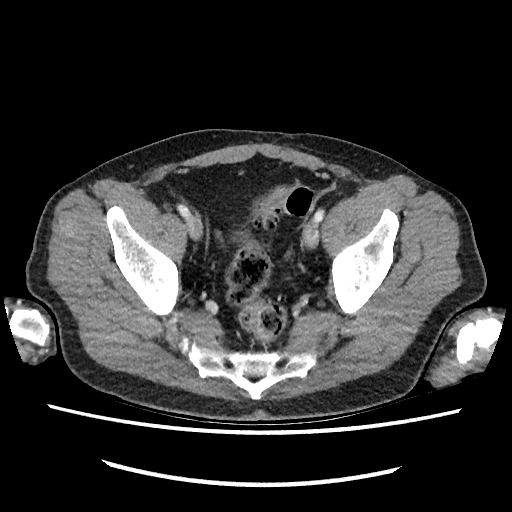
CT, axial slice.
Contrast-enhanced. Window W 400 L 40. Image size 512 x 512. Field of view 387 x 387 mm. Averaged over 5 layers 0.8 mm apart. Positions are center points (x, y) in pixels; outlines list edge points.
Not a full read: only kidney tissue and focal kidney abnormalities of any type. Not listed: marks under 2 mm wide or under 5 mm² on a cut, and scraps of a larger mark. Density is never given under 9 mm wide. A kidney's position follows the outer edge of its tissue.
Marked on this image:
This slice is about 14 cm below the level of the kidney and shows no kidney.